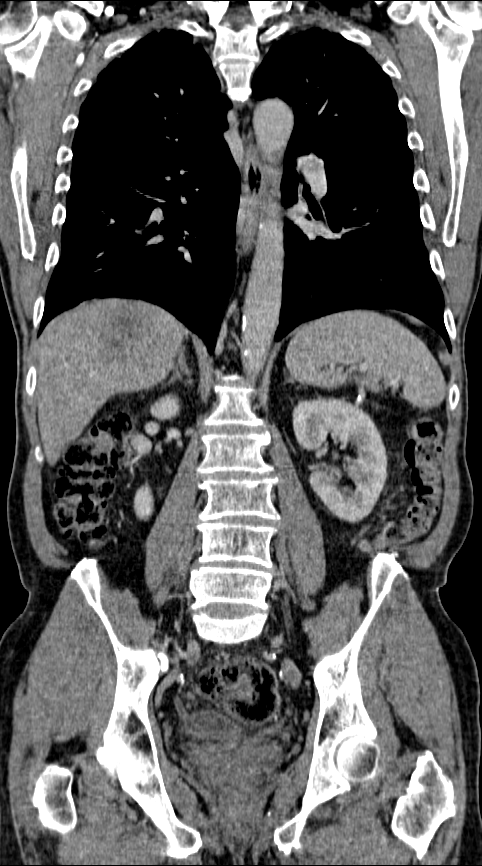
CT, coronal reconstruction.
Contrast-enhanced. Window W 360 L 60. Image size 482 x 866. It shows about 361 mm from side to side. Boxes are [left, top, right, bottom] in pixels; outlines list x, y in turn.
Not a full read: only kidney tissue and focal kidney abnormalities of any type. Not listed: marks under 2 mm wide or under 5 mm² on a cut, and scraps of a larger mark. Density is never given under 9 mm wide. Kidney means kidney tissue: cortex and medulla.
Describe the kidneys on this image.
Right kidney tissue: in two parts, outline [139, 435, 142, 435, 149, 441, 152, 442, 151, 444, 152, 451, 139, 451, 134, 445, 133, 438, 137, 437] and outline [164, 397, 171, 397, 177, 402, 177, 413, 175, 414, 172, 419, 162, 419, 151, 413, 153, 407]. Left kidney tissue: [291, 397, 389, 523].
No focal abnormality is recorded in either kidney on this cut.